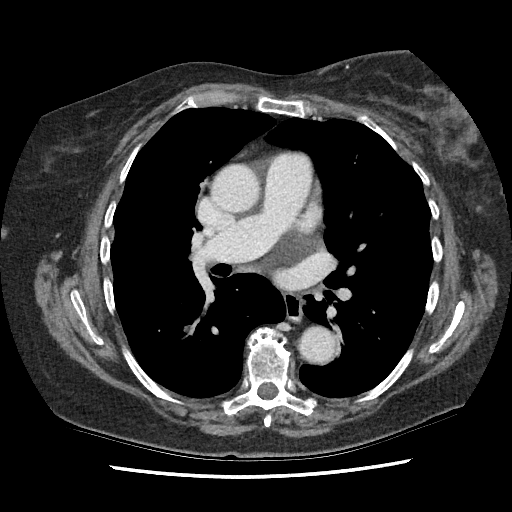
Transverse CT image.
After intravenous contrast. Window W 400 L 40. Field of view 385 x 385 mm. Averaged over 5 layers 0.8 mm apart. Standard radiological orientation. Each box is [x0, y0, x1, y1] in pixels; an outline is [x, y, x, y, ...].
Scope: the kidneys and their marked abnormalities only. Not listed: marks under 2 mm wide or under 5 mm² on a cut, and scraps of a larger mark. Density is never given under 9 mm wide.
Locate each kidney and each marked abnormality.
This slice is about 9 cm above the level of the kidneys and shows no kidney.